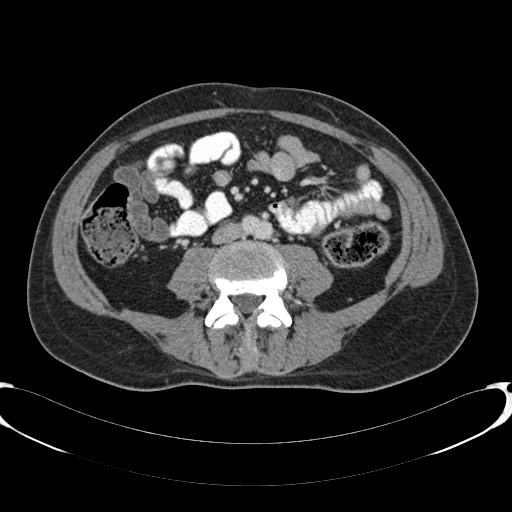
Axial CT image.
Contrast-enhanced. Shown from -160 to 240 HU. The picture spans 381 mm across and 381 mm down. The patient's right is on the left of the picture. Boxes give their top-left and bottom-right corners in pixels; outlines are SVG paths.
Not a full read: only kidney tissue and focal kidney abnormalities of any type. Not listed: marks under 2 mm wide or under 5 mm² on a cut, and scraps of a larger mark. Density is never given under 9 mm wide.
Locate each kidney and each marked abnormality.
This slice is less than 3 cm below the level of the kidneys and shows no kidney.